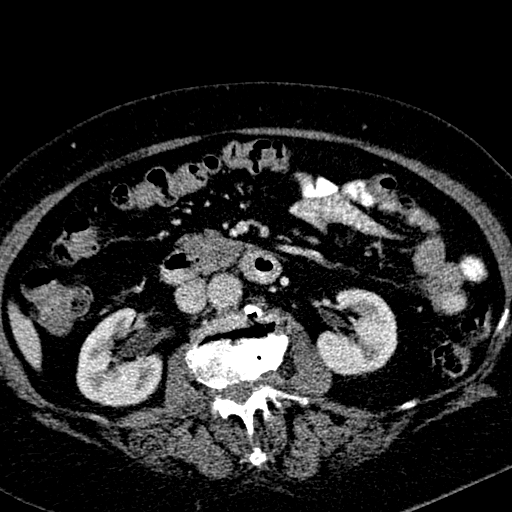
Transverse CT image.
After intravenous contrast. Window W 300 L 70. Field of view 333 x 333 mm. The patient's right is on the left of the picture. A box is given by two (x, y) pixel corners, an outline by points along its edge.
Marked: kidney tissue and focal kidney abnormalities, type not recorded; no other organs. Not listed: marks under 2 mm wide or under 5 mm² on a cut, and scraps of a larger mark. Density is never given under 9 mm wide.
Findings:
Right kidney tissue: (75, 307)-(163, 409), at the level of its mid portion. Left kidney tissue: (315, 287)-(399, 377); the slice crosses its mid portion.
No focal abnormality is marked in either kidney on this image.